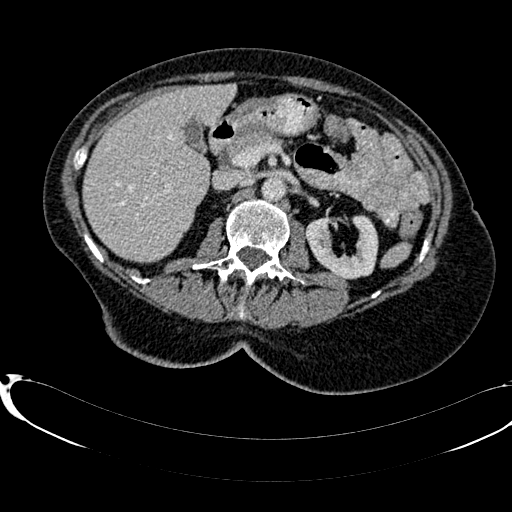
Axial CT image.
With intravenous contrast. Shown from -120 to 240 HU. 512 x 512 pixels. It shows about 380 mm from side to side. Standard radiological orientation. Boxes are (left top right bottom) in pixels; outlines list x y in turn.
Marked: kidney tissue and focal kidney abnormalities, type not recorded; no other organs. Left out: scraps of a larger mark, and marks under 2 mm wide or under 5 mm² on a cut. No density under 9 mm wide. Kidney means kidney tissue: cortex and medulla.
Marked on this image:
The right kidney ends at about this level. Left kidney (304 214 379 281), at the level of its upper pole.
No focal abnormality is recorded in the left kidney on this cut.